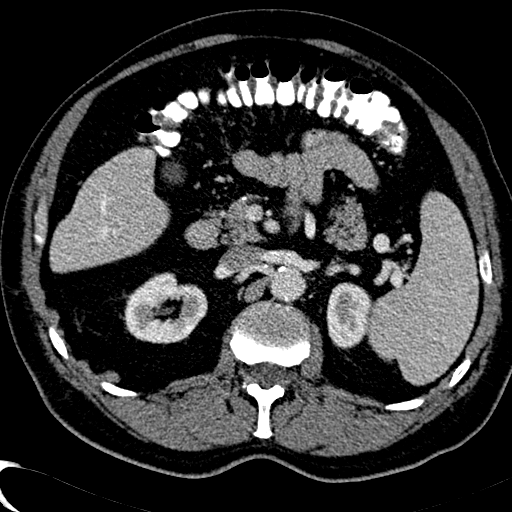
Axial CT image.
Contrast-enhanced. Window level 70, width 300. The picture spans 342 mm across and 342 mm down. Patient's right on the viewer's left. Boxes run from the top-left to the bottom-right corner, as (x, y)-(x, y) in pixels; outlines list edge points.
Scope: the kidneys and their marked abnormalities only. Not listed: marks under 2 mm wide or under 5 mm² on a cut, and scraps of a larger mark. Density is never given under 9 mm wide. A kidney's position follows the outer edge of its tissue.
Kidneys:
Right kidney tissue: outline (162, 274) (174, 275) (177, 278) (177, 283) (179, 286) (196, 286) (199, 289) (201, 289) (205, 297) (207, 298) (207, 313) (199, 321) (195, 329) (183, 340) (179, 340) (176, 343) (167, 344) (148, 343) (147, 341) (139, 340) (138, 338) (136, 338) (127, 328) (127, 301) (129, 300) (130, 295) (136, 289) (143, 286) (151, 278), at the level of its upper pole. Left kidney tissue: outline (338, 284) (355, 284) (356, 286) (361, 287) (370, 298) (370, 313) (365, 330) (365, 335) (358, 343) (350, 347) (337, 346) (332, 341) (331, 336) (329, 335) (327, 324) (329, 296) (331, 295) (332, 290); the slice crosses its upper pole.
No focal abnormality is recorded in either kidney on this cut.